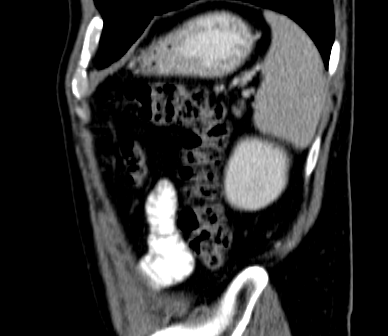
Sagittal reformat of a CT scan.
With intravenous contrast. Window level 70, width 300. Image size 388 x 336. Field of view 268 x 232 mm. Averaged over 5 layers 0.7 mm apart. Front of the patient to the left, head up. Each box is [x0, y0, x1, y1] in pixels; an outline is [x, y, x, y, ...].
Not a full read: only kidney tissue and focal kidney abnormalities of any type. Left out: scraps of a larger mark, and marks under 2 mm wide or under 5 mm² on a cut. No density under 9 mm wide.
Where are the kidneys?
Left kidney [222, 135, 293, 211].
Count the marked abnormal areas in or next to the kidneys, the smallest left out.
None.
No abnormality is recorded in the left kidney on this cut.